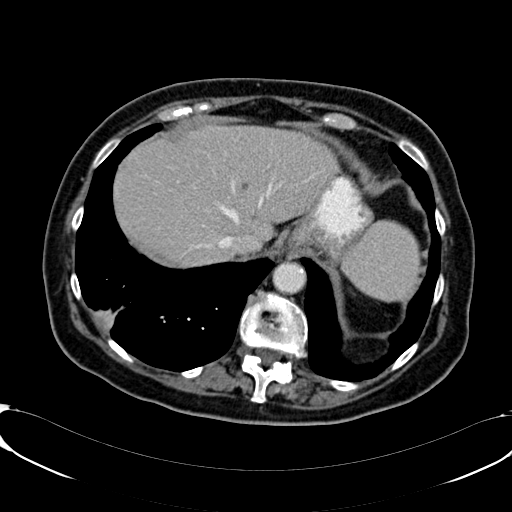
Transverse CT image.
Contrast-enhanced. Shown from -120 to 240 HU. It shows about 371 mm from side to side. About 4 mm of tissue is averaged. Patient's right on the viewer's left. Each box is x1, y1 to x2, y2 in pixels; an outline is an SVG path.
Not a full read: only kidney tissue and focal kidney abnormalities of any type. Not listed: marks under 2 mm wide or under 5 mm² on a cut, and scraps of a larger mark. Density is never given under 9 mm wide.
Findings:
This slice is less than 3 cm above the level of the kidneys and shows no kidney.